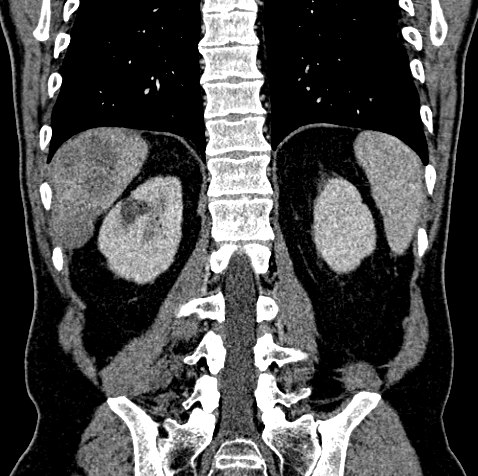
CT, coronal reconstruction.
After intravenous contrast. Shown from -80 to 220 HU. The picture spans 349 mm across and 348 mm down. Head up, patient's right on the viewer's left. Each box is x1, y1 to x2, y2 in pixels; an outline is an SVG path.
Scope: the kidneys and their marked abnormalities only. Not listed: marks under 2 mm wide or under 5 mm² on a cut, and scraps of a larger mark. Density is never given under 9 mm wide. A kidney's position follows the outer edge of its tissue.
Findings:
Right kidney tissue: outline M160 174L164 176L176 177L182 186L183 208L181 241L179 243L178 250L174 260L166 272L158 276L154 282L148 285L139 286L132 282H128L116 275L109 267L107 258L104 256V254L98 246V240L100 238L101 227L108 213L118 203H121V223L126 228L128 225L133 223L138 216L146 214L149 211V206L146 202L138 201L130 197L138 187L147 180Z. Left kidney tissue: outline M332 177H340L344 179L352 184L357 190L360 195L361 201L364 203L371 213V217L374 222L375 228L376 239L374 253L370 257L366 258L353 273H350L348 275H338L331 270L316 250L312 235L315 199L323 184L330 180Z.
[{"finding": "focal abnormality", "kidney": "right", "site": "lateral part", "size": "24 mm", "density": "mean about 20 HU, hypodense to the adjacent parenchyma (110 HU)", "location": "x1=119 y1=197 x2=150 y2=229"}]
No focal abnormality is recorded in the left kidney on this cut.